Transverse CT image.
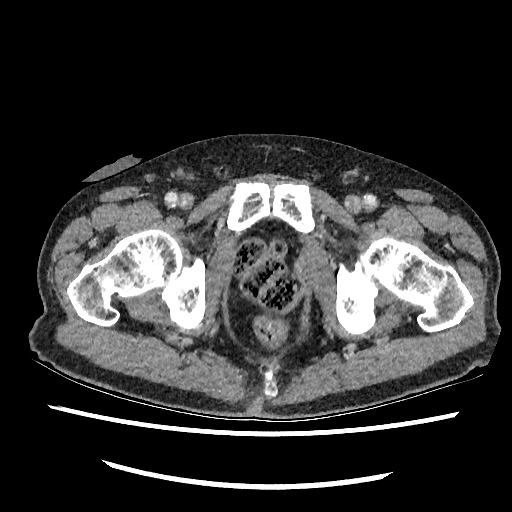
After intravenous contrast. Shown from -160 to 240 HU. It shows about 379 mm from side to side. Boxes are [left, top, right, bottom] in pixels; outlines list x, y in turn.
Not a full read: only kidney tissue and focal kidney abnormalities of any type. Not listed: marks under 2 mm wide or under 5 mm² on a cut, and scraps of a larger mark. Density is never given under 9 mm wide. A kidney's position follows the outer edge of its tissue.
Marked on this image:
No kidney is on this slice, which lies roughly 20 cm below the level of the kidneys.